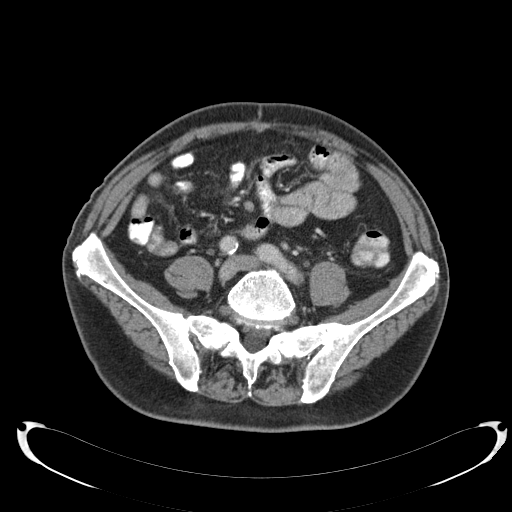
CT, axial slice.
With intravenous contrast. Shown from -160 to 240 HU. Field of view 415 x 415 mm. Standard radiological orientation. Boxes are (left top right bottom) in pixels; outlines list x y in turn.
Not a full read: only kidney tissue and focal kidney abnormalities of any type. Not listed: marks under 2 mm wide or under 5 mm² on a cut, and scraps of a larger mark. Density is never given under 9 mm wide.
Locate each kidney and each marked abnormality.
The slice lies below the level of the kidneys, by about 4 cm; no kidney tissue is cut.